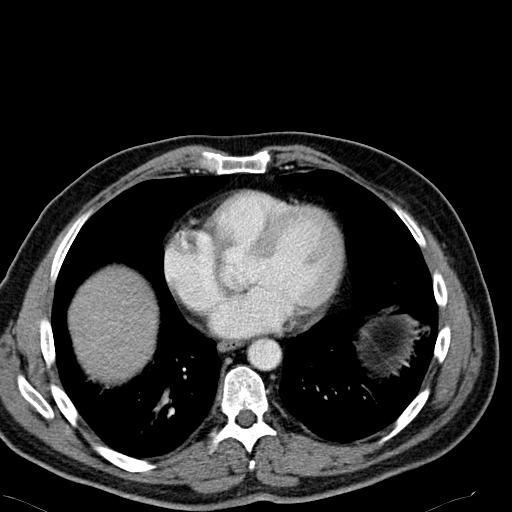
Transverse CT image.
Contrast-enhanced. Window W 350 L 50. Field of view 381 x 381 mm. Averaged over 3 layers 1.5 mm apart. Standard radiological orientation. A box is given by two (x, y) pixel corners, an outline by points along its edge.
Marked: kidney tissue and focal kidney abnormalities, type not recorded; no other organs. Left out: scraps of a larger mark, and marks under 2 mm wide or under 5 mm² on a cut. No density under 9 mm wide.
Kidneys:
No kidney is on this slice, which lies roughly 10 cm above the level of the kidneys.